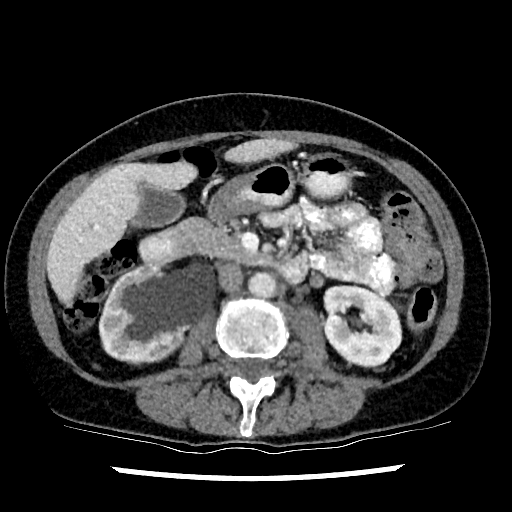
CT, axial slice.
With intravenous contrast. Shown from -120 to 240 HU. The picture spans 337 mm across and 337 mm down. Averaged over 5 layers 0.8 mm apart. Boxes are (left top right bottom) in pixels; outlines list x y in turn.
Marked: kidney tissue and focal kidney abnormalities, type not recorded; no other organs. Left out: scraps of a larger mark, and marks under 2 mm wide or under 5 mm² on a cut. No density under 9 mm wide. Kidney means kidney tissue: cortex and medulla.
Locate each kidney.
Right kidney tissue: outline (140 266 160 266 161 271 163 272 163 277 150 278 146 283 141 284 140 286 135 286 134 284 129 291 128 296 123 302 123 307 128 311 129 315 132 318 132 324 128 328 128 332 133 337 138 337 139 339 140 337 143 337 144 339 149 339 153 334 166 333 167 331 182 331 184 333 184 340 182 341 182 345 167 359 161 360 160 362 141 363 140 365 137 365 136 363 115 359 105 351 105 349 103 348 102 337 99 333 99 323 100 318 102 317 103 308 105 307 106 301 108 300 108 293 111 291 114 284 125 273 130 272 131 270 136 269), at the level of its interpolar region. Left kidney tissue: outline (337 286 356 286 362 287 363 289 371 290 372 292 377 293 382 298 386 299 397 310 398 317 400 318 401 333 403 334 403 339 401 340 401 345 398 347 397 351 394 352 390 359 383 365 376 366 375 368 372 368 371 366 356 365 355 363 348 362 331 345 330 341 328 340 325 334 325 321 326 317 328 319 328 318 328 312 325 308 324 296 328 290).
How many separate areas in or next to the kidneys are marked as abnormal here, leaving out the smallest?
None.
No focal abnormality is marked in either kidney on this image.